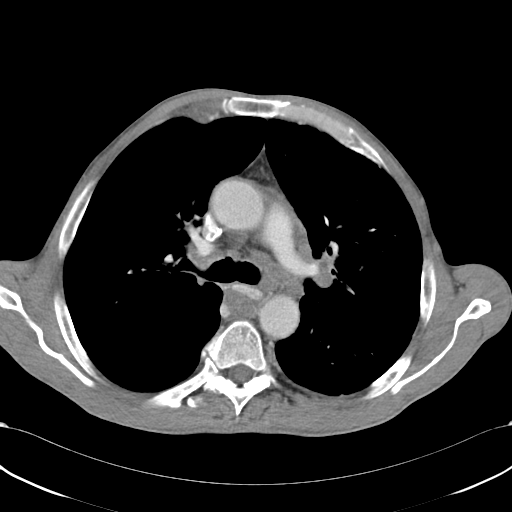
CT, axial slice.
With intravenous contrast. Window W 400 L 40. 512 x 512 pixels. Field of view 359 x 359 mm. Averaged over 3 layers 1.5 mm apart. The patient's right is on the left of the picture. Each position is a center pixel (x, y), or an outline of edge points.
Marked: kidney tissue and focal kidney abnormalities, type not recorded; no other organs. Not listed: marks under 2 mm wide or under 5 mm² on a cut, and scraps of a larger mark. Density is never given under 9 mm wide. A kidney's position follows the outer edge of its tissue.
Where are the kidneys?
This slice is about 21 cm above the level of the kidney and shows no kidney.
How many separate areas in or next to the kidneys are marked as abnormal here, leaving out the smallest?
None.